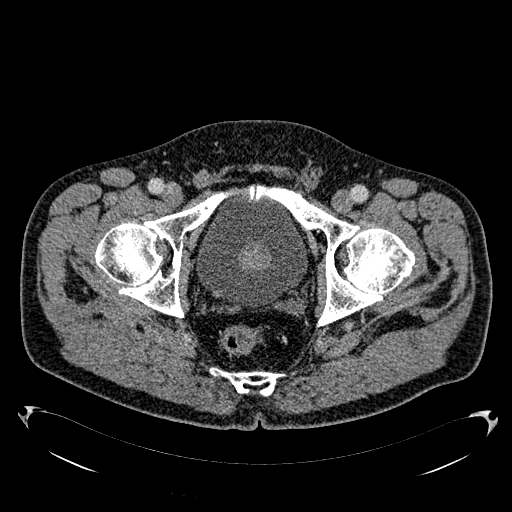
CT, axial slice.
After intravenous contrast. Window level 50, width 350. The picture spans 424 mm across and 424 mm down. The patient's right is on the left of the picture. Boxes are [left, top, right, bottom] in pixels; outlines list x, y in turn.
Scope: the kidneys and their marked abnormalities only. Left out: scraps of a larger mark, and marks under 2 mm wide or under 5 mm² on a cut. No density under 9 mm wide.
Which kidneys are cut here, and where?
This slice is about 18 cm below the level of the kidney and shows no kidney.
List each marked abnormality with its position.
None.